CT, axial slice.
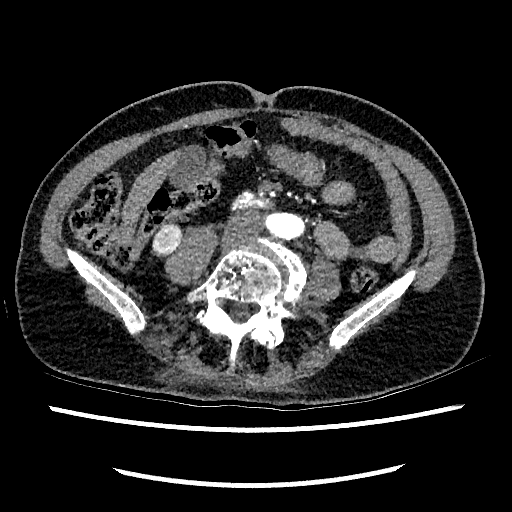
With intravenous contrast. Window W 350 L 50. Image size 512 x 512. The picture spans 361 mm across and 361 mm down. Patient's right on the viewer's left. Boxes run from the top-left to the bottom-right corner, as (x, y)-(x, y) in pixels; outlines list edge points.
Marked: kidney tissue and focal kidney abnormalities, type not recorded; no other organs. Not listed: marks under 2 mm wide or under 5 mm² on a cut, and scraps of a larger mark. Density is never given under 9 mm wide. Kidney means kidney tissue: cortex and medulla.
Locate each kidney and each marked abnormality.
Right kidney (152, 223)-(184, 258), at the level of its lower third. No left kidney on this image.
The right kidney shows no marked focal lesion here.